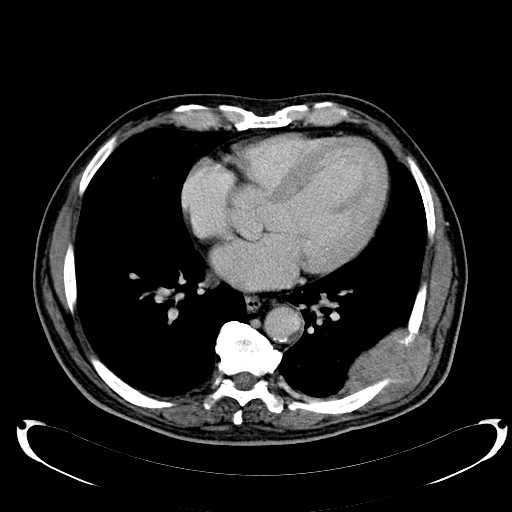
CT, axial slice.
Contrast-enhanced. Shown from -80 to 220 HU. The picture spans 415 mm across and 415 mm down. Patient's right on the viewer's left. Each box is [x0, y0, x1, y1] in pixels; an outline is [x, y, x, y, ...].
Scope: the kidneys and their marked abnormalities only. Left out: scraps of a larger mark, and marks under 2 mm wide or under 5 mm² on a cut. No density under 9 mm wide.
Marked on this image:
No kidney is on this slice, which lies roughly 13 cm above the level of the kidneys.